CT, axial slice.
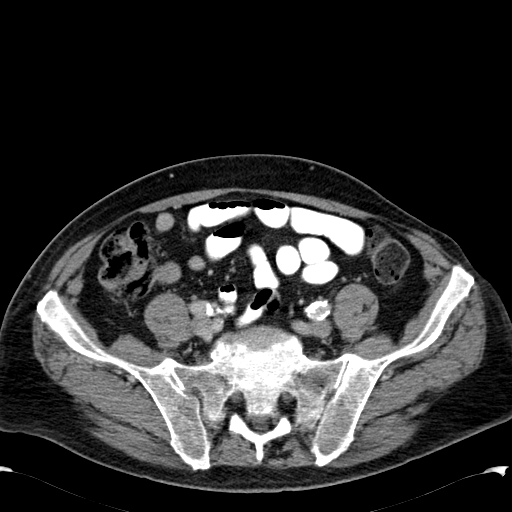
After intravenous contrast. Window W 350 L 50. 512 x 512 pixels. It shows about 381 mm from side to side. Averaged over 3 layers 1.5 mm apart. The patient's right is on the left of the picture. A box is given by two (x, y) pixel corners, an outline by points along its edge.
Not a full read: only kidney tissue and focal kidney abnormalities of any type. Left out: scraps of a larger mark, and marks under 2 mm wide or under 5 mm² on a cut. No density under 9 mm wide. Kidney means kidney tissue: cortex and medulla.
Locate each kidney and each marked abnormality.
The slice lies below the level of the kidneys, by roughly 9 cm; no kidney tissue is cut.